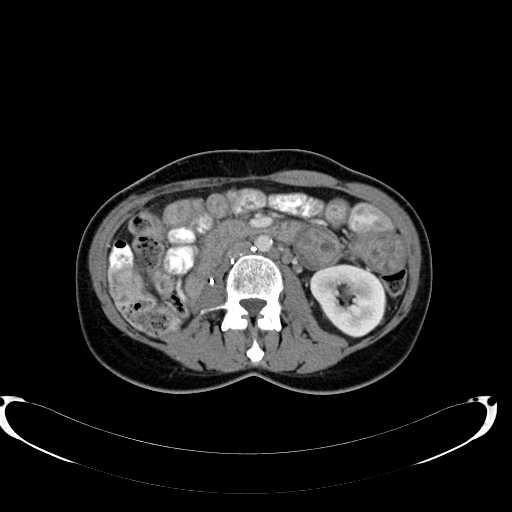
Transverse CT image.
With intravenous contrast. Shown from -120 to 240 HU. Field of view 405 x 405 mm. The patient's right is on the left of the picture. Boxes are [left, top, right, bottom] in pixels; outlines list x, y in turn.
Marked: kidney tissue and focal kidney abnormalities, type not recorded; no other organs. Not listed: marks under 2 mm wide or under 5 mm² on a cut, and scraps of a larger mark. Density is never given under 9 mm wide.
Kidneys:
The right renal fossa holds no kidney. Left kidney tissue: [309, 263, 387, 338].
No abnormality is recorded in the left kidney on this cut.